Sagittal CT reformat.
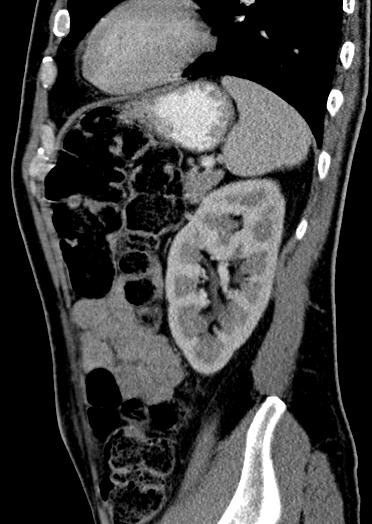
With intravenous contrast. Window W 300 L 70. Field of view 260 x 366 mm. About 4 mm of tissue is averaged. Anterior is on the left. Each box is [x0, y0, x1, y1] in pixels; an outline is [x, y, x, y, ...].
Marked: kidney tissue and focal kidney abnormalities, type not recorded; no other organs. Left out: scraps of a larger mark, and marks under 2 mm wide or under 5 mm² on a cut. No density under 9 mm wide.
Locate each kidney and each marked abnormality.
Left kidney [164, 178, 287, 378].
The left kidney shows no marked focal abnormality here.